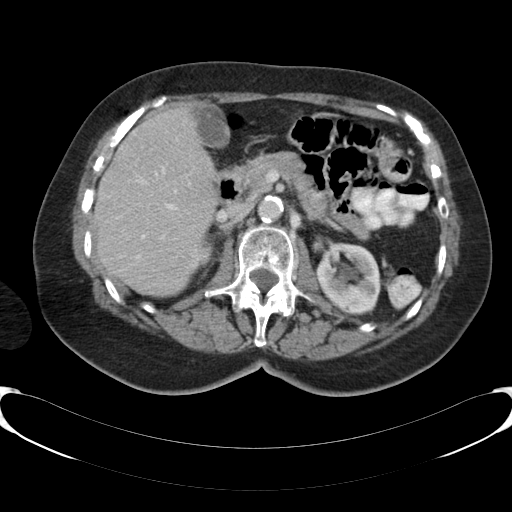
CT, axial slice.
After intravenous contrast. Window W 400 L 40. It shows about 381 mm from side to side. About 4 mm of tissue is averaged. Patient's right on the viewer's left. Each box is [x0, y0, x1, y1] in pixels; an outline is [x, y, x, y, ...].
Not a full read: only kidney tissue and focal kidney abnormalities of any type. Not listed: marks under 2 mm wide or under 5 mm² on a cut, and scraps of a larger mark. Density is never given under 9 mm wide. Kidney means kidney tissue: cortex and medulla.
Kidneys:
Right kidney [195, 242, 212, 267]. Left kidney tissue: [315, 241, 382, 315].
Focal abnormality of the left kidney, at [345, 305, 350, 311]; under 5 mm on this cut.